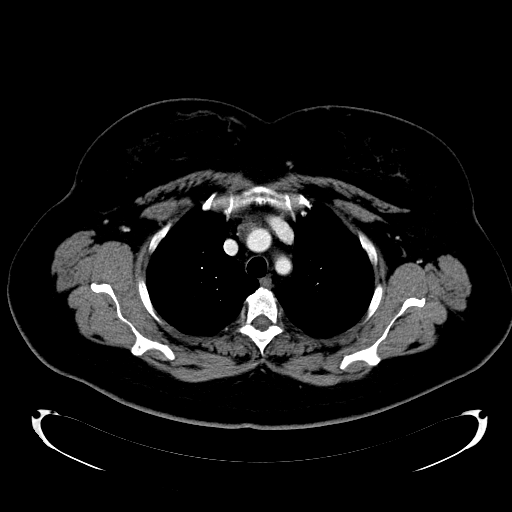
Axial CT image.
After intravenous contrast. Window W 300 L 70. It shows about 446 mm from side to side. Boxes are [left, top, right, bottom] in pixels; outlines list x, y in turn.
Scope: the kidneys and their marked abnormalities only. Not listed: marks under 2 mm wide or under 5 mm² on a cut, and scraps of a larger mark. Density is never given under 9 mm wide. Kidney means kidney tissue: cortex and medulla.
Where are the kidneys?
This slice is roughly 21 cm above the level of the kidneys and shows no kidney.
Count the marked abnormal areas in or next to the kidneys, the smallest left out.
None.